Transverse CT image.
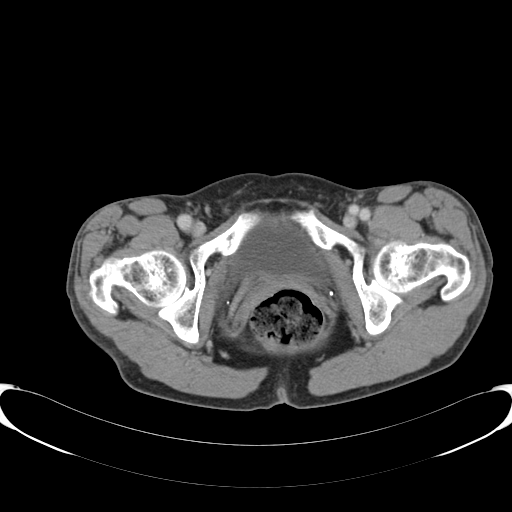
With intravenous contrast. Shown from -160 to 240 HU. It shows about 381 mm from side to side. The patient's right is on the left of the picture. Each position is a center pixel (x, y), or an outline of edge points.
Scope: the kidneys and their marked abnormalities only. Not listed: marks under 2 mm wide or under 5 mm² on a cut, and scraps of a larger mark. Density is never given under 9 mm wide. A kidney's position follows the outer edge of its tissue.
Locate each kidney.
No kidney is on this slice, which lies about 15 cm below the level of the kidneys.
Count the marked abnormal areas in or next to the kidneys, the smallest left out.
None.